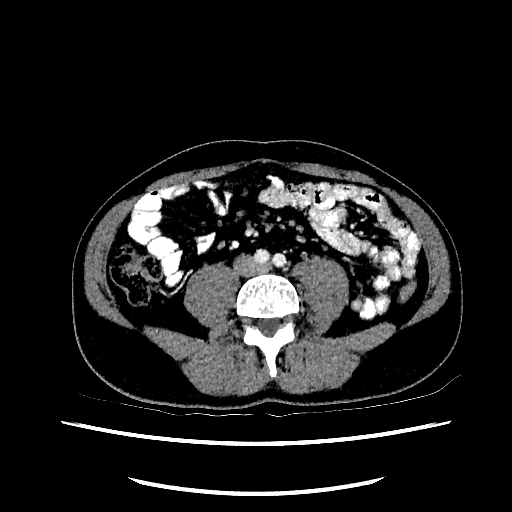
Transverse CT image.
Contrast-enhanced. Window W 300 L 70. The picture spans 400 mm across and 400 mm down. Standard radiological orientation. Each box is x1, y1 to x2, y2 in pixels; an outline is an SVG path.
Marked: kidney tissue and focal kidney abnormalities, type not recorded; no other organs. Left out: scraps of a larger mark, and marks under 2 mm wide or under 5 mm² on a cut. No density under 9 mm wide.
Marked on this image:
This slice is roughly 3 cm below the level of the kidneys and shows no kidney.